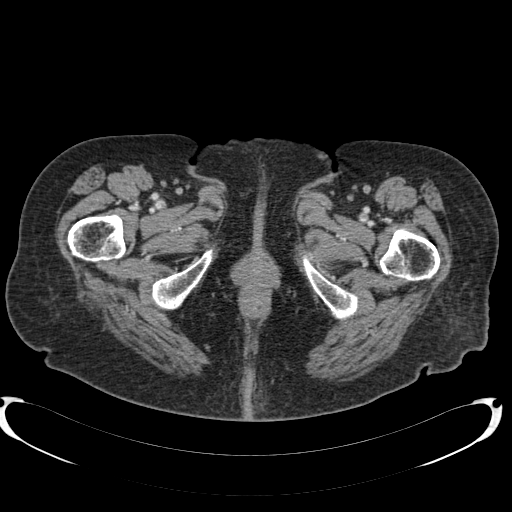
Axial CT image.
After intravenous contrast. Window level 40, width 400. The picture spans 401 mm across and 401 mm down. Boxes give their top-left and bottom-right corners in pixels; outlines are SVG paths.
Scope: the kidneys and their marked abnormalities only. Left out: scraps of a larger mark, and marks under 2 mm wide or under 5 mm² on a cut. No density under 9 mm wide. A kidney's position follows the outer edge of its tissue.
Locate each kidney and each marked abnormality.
No kidney is on this slice, which lies about 19 cm below the level of the kidneys.